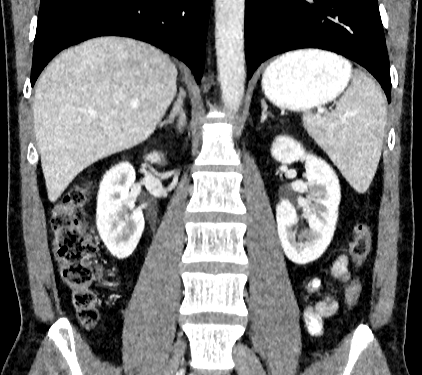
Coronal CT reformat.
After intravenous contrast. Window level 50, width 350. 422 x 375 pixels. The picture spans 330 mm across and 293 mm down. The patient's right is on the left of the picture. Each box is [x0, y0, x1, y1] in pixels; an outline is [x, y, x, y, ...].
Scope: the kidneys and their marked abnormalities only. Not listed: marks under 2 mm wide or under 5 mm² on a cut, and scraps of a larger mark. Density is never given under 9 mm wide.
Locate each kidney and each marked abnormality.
Right kidney tissue: in two parts, outline [128, 163, 134, 167, 134, 181, 130, 187, 130, 192, 127, 199, 133, 203, 136, 208, 141, 210, 145, 225, 143, 228, 140, 242, 137, 247, 129, 257, 119, 259, 115, 257, 115, 255, 105, 244, 99, 231, 96, 219, 98, 213, 97, 199, 103, 179, 108, 172, 118, 165] and [143, 151, 164, 164]. The left renal parenchyma is at [269, 134, 343, 266].
No lesion is recorded in either kidney on this cut.